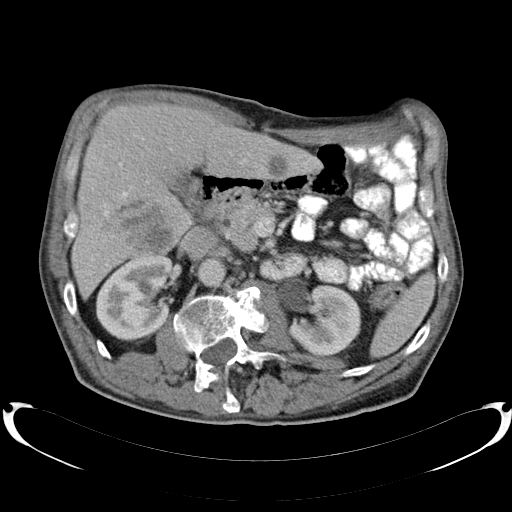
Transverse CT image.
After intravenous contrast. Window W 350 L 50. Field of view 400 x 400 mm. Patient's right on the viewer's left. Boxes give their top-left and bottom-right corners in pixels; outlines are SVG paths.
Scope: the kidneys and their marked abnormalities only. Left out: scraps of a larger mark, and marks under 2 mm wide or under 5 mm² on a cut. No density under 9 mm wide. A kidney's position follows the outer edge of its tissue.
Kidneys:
Right kidney tissue: x1=94 y1=254 x2=174 y2=341, at the level of its middle third. The left renal parenchyma is at x1=289 y1=283 x2=363 y2=358.
No focal abnormality is marked in either kidney on this image.